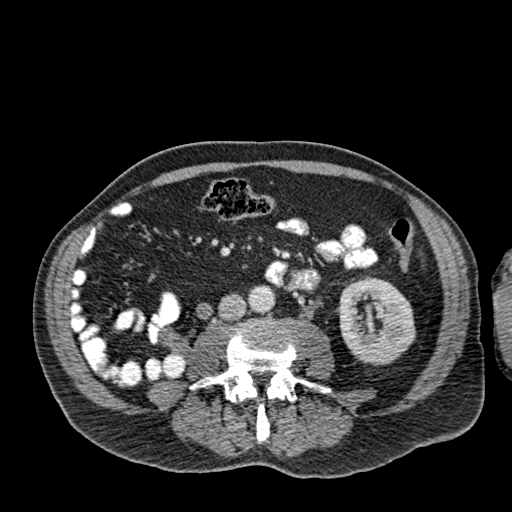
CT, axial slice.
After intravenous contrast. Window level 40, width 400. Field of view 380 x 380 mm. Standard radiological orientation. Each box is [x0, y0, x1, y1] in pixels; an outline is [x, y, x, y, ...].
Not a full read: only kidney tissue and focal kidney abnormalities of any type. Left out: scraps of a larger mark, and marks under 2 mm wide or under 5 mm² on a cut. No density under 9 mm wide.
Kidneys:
The right kidney is not seen on this cut. Left kidney tissue: [338, 277, 417, 367]; the slice crosses its lower pole.
No lesion is recorded in the left kidney on this cut.